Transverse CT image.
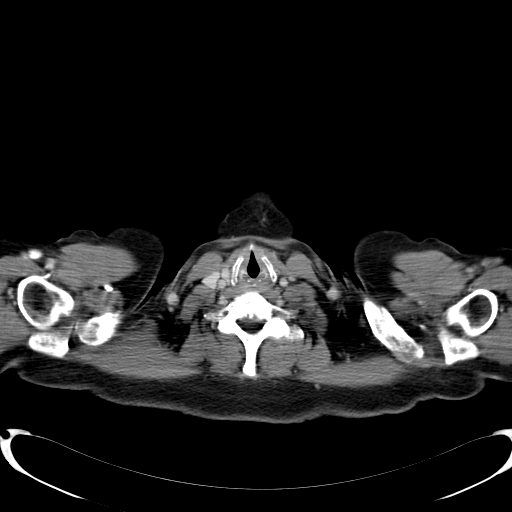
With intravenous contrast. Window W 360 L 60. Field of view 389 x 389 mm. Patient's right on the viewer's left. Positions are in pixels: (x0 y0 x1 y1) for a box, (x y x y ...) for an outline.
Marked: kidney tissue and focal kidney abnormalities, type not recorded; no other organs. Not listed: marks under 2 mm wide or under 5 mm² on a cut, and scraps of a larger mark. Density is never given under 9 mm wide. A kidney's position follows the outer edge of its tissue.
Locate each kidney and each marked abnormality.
This slice is about 27 cm above the level of the kidneys and shows no kidney.